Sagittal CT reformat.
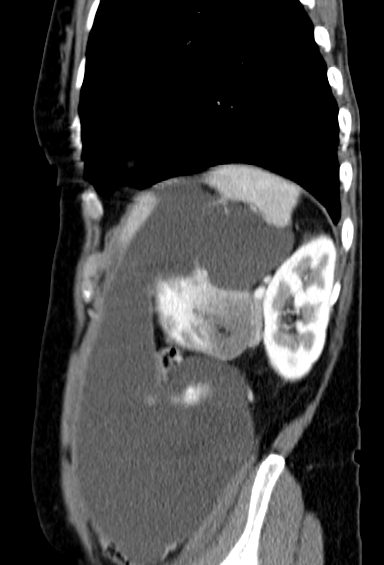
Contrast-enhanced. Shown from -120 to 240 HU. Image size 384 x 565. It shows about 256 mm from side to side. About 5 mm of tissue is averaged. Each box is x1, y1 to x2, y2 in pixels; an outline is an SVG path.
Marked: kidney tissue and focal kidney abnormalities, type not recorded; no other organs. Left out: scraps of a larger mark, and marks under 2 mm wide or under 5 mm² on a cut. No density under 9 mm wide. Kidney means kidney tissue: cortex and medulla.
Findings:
Left kidney tissue: outline M319 236L329 237L332 240L337 251V259L329 304V318L324 347L321 354L306 375L297 380H286L277 373L271 365L267 355V351L264 344V299L267 289L283 262L292 255L300 246Z.
No lesion is recorded in the left kidney on this cut.